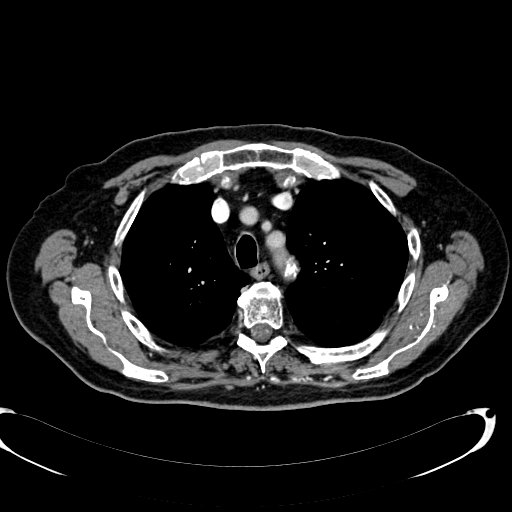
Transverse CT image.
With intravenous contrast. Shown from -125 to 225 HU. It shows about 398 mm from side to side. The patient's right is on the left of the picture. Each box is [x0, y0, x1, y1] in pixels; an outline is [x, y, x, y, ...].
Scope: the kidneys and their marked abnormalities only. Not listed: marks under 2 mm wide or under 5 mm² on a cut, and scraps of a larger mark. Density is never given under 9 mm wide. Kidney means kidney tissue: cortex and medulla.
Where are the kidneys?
The slice lies above the level of the kidneys, by about 20 cm; no kidney tissue is cut.
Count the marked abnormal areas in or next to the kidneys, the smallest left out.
None.